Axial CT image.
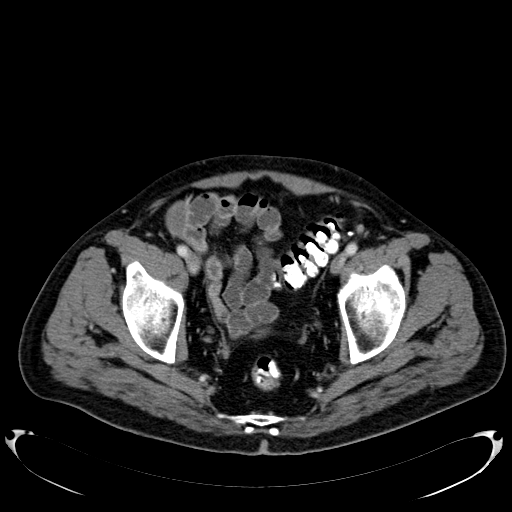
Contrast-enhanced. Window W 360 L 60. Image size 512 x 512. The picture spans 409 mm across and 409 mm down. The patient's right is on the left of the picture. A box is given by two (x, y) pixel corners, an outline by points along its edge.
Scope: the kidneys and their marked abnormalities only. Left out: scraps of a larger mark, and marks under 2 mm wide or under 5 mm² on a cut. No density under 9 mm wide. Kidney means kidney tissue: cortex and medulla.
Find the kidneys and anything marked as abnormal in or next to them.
No kidney is on this slice, which lies roughly 15 cm below the level of the kidneys.